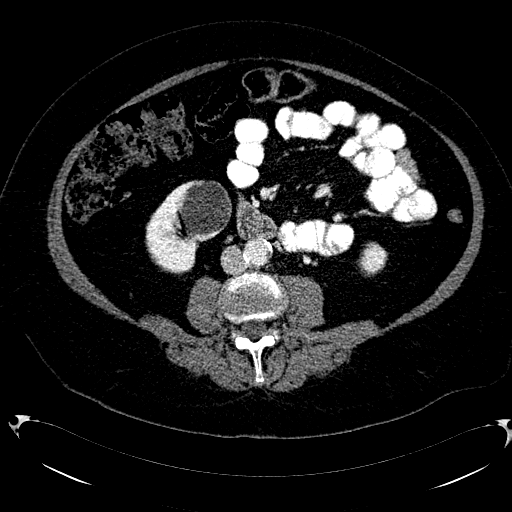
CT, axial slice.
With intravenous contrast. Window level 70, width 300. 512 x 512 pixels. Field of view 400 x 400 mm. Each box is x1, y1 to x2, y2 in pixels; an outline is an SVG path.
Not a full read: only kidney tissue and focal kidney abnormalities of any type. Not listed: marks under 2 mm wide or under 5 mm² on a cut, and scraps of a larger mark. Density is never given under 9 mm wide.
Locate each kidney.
Right kidney tissue: outline M191 181L199 182L193 186L188 191L180 208L182 219L178 221V229L179 233L182 236H185L187 234V229L198 234H207L217 231L223 226L229 214V205L226 195L222 187L226 189L231 199L232 214L227 226L217 236L211 239L194 242L195 259L192 267L186 272L174 273L162 268L154 259L146 240V229L150 219L165 201L166 198L178 187Z. Left kidney x1=358 y1=241 x2=389 y2=276; the slice crosses its lower pole.
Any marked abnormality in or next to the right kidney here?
Yes. 42 by 38 mm focal abnormality of the right kidney, anteromedial part, outline M198 183H214L219 185L224 190L229 204V215L223 227L218 231L208 234H197L190 231L184 225L180 212V207L186 193L192 186Z; about 10 HU inside, darker than the nearby kidney tissue (about 125 HU).
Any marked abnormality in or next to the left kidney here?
None to list on this cut.